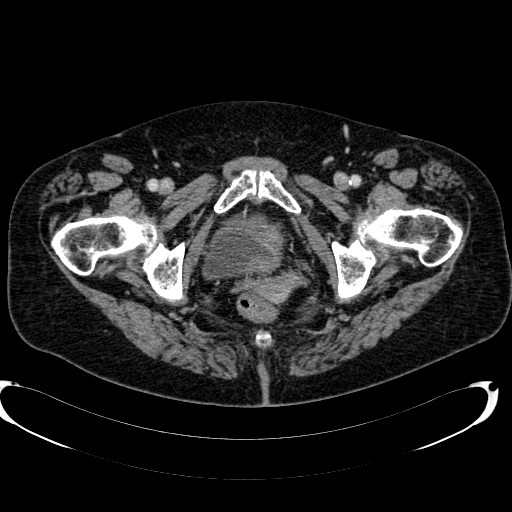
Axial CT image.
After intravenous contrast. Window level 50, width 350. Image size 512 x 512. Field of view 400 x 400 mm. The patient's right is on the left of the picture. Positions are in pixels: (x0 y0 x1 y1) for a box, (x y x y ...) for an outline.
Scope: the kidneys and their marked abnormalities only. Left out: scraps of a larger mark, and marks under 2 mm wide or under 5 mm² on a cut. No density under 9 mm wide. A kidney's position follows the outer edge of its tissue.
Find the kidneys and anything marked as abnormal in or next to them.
The slice lies below the level of the kidneys, by about 15 cm; no kidney tissue is cut.